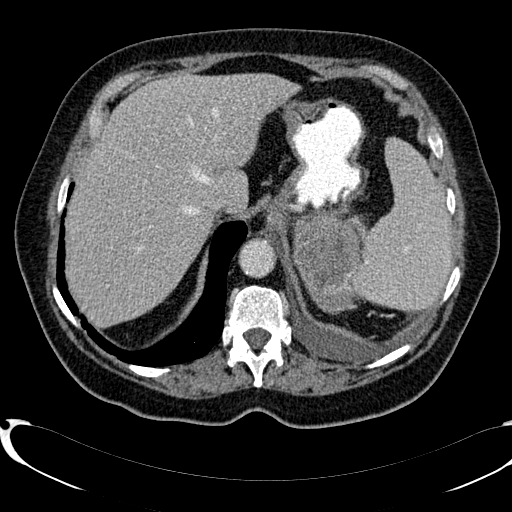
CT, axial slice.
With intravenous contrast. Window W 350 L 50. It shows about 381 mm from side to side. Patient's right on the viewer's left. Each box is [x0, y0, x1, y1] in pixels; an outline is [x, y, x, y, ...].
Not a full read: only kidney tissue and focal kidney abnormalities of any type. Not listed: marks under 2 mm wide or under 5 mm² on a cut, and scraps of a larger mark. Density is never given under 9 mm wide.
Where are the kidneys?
The right kidney is not seen on this cut. No left kidney tissue is outlined on this cut, only the mass.
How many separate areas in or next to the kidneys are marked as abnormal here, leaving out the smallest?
One.
Mass next to the left kidney, 70 mm, outline [318, 218, 331, 218, 346, 222, 352, 225, 357, 230, 359, 235, 358, 258, 353, 272, 353, 299, 348, 306, 339, 310, 326, 310, 315, 302, 296, 264, 295, 252, 299, 227, 302, 223, 306, 221]; more likely adrenal than renal; average density 50 HU.